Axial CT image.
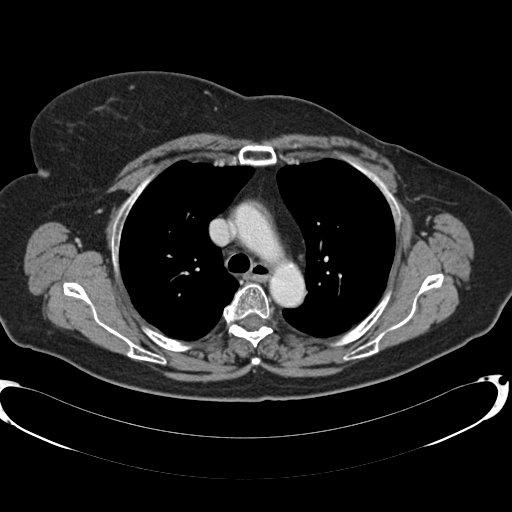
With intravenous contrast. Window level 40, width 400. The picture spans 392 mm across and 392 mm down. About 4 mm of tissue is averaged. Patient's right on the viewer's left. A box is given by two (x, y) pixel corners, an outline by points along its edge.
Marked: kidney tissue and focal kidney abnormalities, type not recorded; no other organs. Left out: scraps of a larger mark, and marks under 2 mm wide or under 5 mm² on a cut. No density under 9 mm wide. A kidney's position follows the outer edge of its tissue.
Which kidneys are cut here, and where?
No kidney is on this slice, which lies about 16 cm above the level of the kidneys.
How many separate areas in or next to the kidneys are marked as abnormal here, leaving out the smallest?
None.